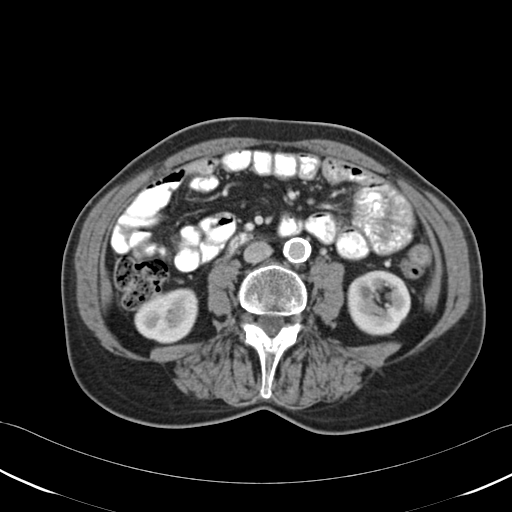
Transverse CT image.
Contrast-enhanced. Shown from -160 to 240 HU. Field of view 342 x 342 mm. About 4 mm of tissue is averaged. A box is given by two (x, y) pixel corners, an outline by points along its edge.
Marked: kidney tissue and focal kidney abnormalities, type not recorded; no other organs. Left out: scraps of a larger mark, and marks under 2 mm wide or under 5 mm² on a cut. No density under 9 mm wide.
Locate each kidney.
The right renal parenchyma is at (134, 287)-(200, 345); the slice crosses its lower third. The left renal parenchyma is at (347, 269)-(413, 337); the slice crosses its lower third.
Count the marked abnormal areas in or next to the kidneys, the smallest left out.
One.
- Abnormality of the left kidney, at (358, 284)-(372, 299); seen only at its margin on this cut.
No abnormality is recorded in the right kidney on this cut.